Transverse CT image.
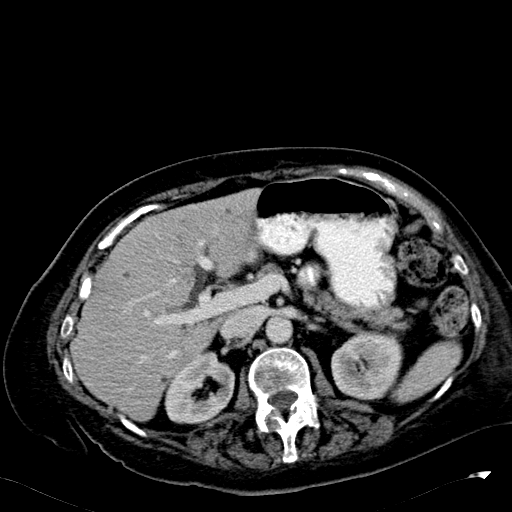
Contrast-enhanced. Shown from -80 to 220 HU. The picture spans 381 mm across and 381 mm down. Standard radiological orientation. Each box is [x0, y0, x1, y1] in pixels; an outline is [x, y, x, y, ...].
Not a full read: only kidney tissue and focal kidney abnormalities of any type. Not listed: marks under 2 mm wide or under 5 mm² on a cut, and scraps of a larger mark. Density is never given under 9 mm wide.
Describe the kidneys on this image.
The right renal parenchyma is at [163, 350, 237, 426]. Left kidney [329, 332, 404, 401], cut through its upper third.
No focal lesion is recorded in either kidney on this cut.